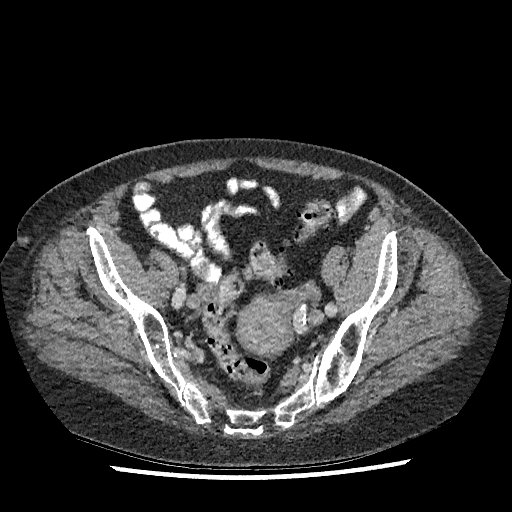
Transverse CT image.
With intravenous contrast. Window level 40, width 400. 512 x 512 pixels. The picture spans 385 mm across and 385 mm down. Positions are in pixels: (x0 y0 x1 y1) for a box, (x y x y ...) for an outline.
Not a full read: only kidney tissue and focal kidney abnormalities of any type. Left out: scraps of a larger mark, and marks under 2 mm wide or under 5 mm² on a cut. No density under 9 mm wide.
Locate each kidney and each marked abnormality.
No kidney is on this slice, which lies about 11 cm below the level of the kidneys.